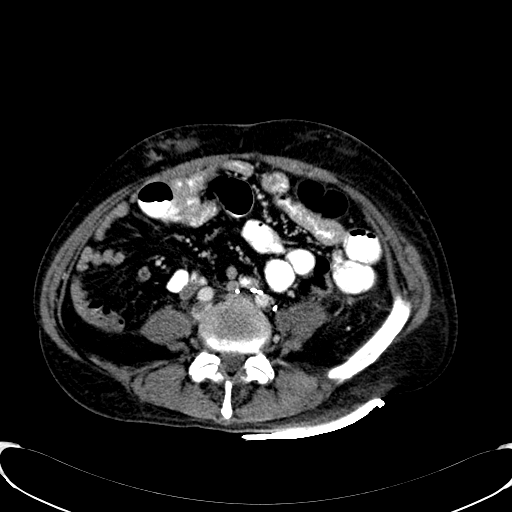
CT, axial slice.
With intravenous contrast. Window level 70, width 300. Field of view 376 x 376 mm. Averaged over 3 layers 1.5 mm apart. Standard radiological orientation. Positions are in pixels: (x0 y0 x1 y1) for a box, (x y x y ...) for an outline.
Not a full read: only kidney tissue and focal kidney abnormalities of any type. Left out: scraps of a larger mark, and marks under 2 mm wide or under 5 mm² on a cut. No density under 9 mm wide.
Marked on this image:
No kidney is on this slice, which lies roughly 3 cm below the level of the kidneys.